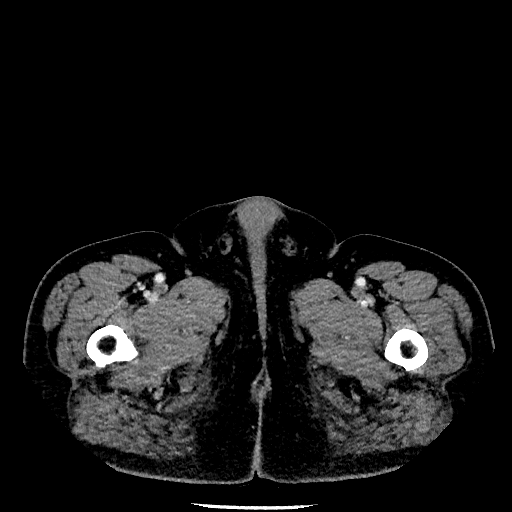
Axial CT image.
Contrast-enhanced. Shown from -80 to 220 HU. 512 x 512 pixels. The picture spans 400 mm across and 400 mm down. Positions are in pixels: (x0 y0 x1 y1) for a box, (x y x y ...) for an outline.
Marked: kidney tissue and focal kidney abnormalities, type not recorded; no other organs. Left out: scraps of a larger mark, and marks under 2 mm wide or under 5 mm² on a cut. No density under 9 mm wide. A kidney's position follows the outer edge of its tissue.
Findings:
No kidney is on this slice, which lies roughly 24 cm below the level of the kidney.